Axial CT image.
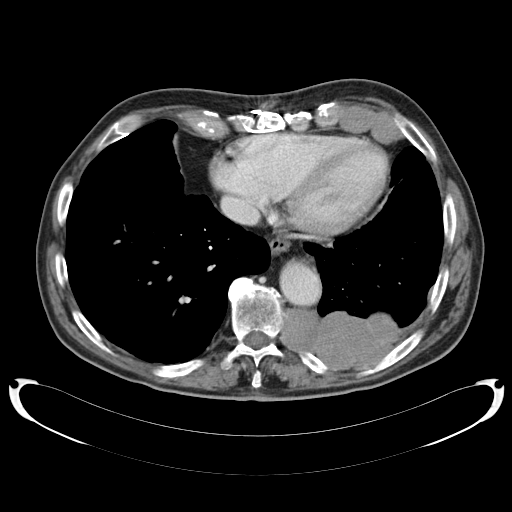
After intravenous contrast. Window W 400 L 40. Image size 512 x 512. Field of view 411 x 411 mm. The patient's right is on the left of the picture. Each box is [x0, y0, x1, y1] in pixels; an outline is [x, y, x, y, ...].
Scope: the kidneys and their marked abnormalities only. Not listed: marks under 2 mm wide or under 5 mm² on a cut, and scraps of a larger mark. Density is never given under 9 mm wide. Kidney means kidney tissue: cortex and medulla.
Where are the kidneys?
This slice is about 7 cm above the level of the kidneys and shows no kidney.
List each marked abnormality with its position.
None.